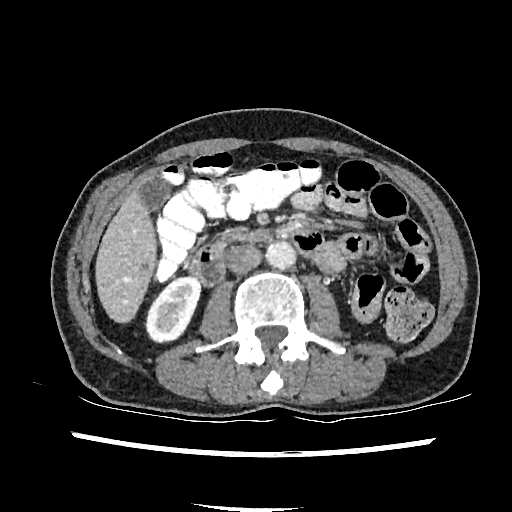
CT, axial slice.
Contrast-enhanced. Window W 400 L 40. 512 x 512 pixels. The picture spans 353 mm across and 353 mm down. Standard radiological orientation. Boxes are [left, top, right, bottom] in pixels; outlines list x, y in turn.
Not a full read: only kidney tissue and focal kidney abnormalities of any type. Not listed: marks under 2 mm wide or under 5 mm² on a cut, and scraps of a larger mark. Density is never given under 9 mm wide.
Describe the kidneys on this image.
Right kidney tissue: [144, 275, 202, 344], at the level of its lower third. No left kidney on this image.
No focal abnormality is marked in the right kidney on this image.